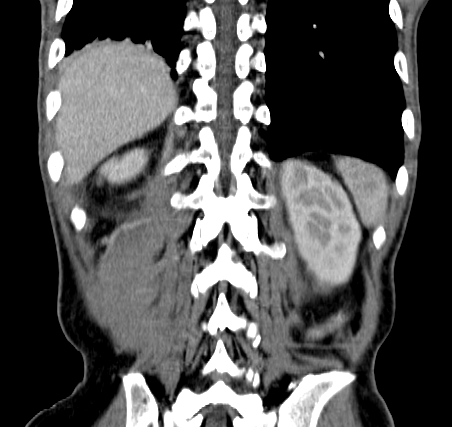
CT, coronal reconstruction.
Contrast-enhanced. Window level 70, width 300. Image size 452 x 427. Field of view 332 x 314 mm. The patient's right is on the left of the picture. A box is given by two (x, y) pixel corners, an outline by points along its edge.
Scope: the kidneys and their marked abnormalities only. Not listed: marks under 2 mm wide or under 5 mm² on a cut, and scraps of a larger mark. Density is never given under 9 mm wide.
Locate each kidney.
Right kidney tissue: outline (134, 151) (142, 151) (146, 156) (146, 164) (144, 170) (140, 174) (137, 174) (134, 178) (127, 182) (122, 182) (118, 184) (110, 182) (102, 176) (100, 173) (101, 169) (109, 161) (116, 158) (117, 159) (121, 158) (128, 153). Left kidney tissue: outline (289, 159) (304, 159) (311, 165) (328, 174) (335, 180) (343, 188) (352, 205) (355, 216) (360, 223) (362, 238) (359, 244) (356, 263) (348, 281) (339, 288) (320, 288) (316, 281) (309, 274) (297, 247) (287, 217) (285, 200) (281, 190) (281, 173) (285, 167) (283, 164).
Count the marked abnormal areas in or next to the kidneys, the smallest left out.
None.
No focal abnormality is marked in either kidney on this image.